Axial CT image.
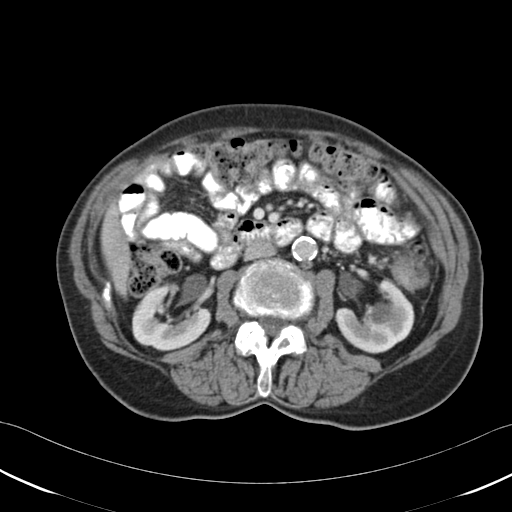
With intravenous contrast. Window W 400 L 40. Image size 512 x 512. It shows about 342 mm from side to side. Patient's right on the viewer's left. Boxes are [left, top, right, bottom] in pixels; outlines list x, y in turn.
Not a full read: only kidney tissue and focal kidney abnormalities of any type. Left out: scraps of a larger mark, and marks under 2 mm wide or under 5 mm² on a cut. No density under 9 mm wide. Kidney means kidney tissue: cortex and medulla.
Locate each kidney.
Right kidney tissue: [130, 284, 212, 352], at the level of its mid portion. Left kidney tissue: outline [385, 280, 394, 283, 409, 299, 410, 303, 412, 304, 414, 312, 413, 326, 410, 330, 409, 335, 403, 340, 399, 341, 391, 349, 386, 350, 385, 352, 377, 353, 365, 352, 364, 350, 353, 346, 349, 341, 347, 341, 344, 338, 344, 336, 341, 334, 340, 329, 338, 328, 337, 321, 335, 320, 335, 314, 340, 308, 349, 308, 351, 311, 353, 311, 356, 318, 360, 322, 363, 322, 365, 317, 368, 315, 370, 309, 370, 316, 372, 320, 378, 323, 383, 323, 386, 321, 390, 314, 390, 309, 388, 306, 389, 304, 385, 301, 385, 299, 383, 298, 382, 291, 379, 289, 379, 284]; the slice crosses its mid portion.
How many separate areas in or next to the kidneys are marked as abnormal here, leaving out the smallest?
One.
1.4 x 1.3 cm abnormality of the left kidney, at [370, 301, 391, 324]; about 20 HU inside, close to water in density, lower than the kidney tissue beside it (about 85 HU).
No abnormality is recorded in the right kidney on this cut.